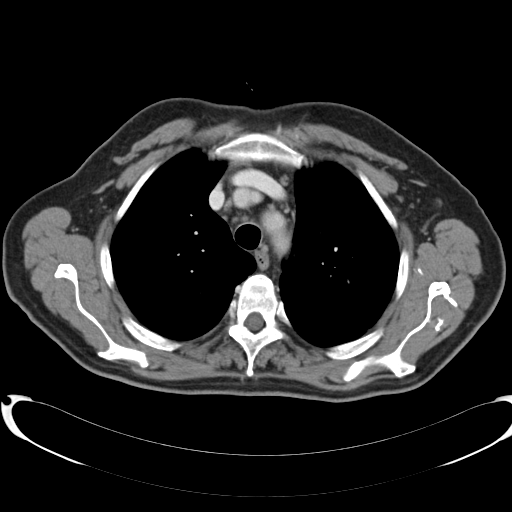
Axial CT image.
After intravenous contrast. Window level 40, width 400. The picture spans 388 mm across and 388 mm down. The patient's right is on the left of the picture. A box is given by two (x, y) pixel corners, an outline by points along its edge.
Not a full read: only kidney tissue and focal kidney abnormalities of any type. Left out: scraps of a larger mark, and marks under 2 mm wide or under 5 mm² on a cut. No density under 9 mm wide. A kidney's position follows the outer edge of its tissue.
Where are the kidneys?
This slice is roughly 24 cm above the level of the kidneys and shows no kidney.
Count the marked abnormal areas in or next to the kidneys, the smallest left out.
None.